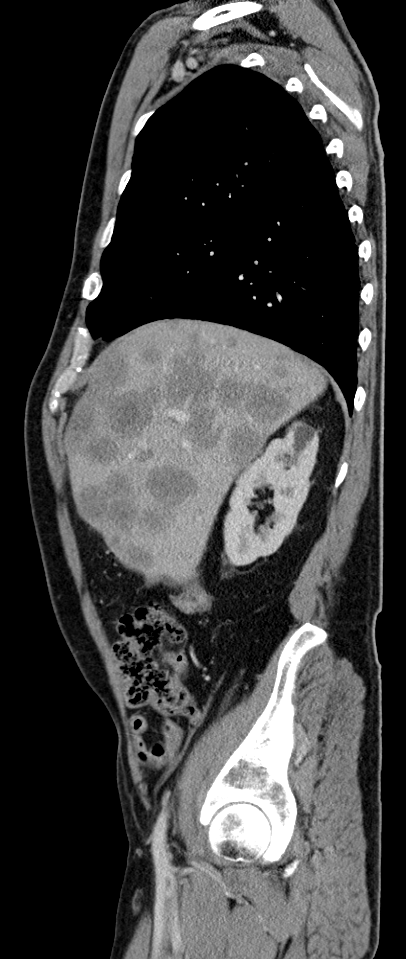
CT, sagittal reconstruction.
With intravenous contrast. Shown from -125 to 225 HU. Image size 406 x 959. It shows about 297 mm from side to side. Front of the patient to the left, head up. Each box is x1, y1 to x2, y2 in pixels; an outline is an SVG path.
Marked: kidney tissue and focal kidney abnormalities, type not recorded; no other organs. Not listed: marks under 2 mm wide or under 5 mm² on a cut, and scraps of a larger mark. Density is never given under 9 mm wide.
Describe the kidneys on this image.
Right kidney tissue: outline M296 423L300 424L294 432V452L299 454L305 448L307 443L313 438L314 432L317 430L318 450L315 465L310 477L308 493L303 504V507L297 515L296 525L290 534L286 537L278 550L273 554L266 557H261L246 566H233L230 563L225 551V521L230 511V500L236 487L237 481L240 476L266 451L271 442L277 438L283 437L289 428Z.
[{"finding": "focal abnormality", "kidney": "right", "site": "posterior upper third", "size": "2.3 x 1.5 cm", "density": "about 10 HU inside, near water density", "location": "x1=292 y1=423 x2=316 y2=455"}]